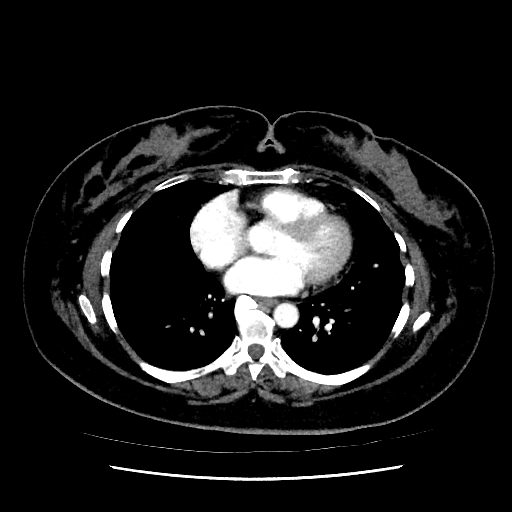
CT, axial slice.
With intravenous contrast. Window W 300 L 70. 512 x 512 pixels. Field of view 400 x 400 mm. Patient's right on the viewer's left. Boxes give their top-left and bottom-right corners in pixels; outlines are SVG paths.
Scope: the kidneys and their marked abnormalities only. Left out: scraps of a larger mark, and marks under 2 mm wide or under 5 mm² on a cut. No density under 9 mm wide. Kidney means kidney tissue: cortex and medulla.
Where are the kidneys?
The slice lies above the level of the kidneys, by about 10 cm; no kidney tissue is cut.
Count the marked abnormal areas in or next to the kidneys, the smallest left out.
None.